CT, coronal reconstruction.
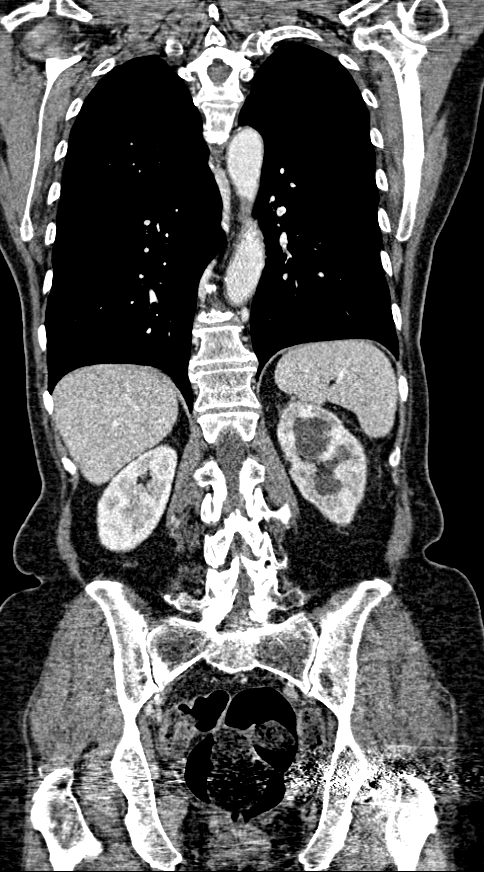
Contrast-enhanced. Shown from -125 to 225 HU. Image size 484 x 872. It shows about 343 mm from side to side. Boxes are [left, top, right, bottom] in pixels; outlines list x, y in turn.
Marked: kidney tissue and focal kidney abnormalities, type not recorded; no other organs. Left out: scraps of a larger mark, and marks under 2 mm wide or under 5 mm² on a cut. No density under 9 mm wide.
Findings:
Right kidney [95, 442, 178, 554]. Left kidney tissue: [276, 399, 369, 527].
No abnormality is recorded in either kidney on this cut.